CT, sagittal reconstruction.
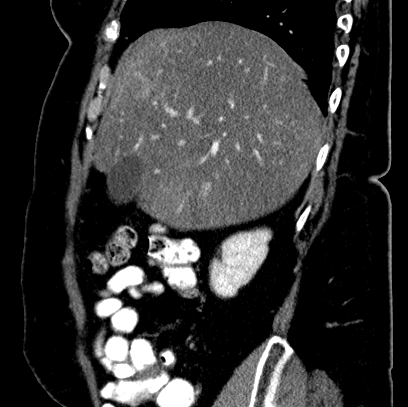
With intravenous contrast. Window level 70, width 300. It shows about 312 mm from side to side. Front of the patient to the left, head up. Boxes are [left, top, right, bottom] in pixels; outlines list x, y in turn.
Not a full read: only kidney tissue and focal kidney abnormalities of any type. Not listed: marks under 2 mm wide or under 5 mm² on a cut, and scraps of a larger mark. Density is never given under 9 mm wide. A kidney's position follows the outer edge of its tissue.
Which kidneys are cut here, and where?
Right kidney tissue: outline [252, 231, 267, 231, 271, 234, 268, 242, 264, 260, 248, 282, 243, 285, 233, 295, 218, 295, 212, 286, 212, 262, 215, 259, 219, 259, 221, 257, 221, 248, 228, 239, 237, 234].
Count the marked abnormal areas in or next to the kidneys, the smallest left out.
None.
The right kidney shows no marked focal lesion here.